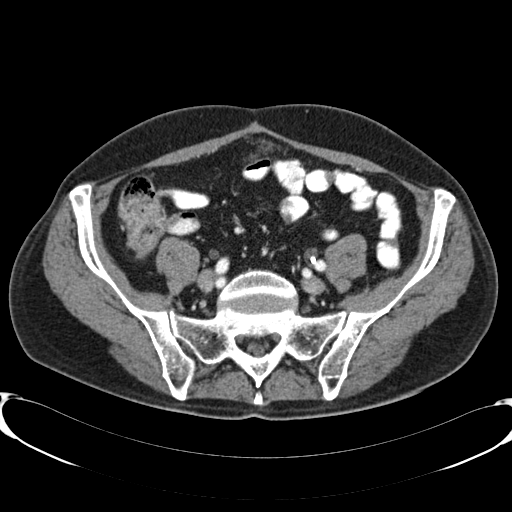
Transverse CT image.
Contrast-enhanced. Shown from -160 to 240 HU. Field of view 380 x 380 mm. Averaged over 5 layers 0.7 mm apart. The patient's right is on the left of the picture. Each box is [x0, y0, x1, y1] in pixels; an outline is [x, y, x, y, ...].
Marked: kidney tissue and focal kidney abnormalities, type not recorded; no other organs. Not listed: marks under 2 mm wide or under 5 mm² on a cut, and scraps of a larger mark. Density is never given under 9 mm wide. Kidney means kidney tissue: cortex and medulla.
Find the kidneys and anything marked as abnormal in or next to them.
The slice lies below the level of the kidneys, by roughly 9 cm; no kidney tissue is cut.